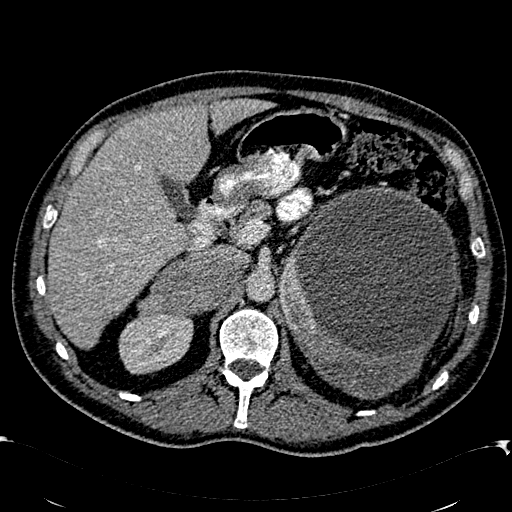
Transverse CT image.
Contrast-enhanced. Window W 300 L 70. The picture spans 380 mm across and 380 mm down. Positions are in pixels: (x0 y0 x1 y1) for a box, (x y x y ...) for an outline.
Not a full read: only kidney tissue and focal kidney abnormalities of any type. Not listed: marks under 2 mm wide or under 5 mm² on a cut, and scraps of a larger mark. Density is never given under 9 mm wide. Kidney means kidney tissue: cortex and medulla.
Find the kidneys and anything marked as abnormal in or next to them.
Right kidney tissue: outline (147 316 186 318 191 321 195 326 194 336 186 353 180 357 174 364 153 373 135 375 131 374 123 364 121 357 121 337 132 322 135 322), cut through its upper third. Left kidney tissue: outline (297 242 299 243 296 250 296 266 304 300 315 320 318 329 325 336 356 353 365 355 389 355 414 350 428 343 437 335 428 357 406 386 383 398 363 399 348 393 321 376 306 360 297 346 293 335 288 327 281 306 279 294 280 280 287 264 287 261).
The left kidney has a focal lesion of 13.0 x 12.2 cm, outline (358 190 394 190 408 194 427 206 442 221 450 235 452 242 454 243 455 251 458 258 458 278 452 300 443 323 438 333 429 343 409 352 390 355 364 355 352 352 327 338 318 330 315 321 304 301 296 267 296 249 300 241 301 235 315 211 323 203 339 195); attenuation near 15 HU, darker than the nearby kidney tissue (about 55 HU).
No focal lesion is recorded in the right kidney on this cut.